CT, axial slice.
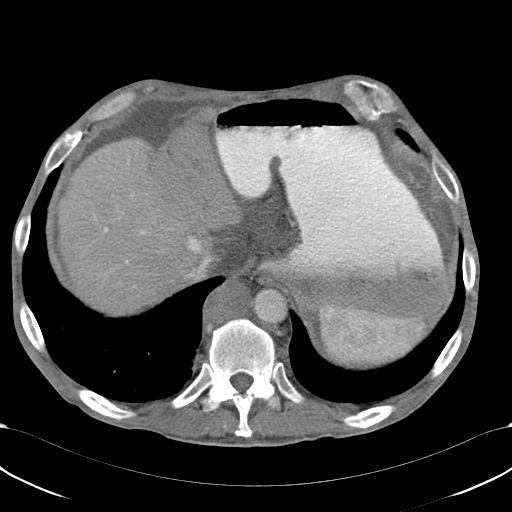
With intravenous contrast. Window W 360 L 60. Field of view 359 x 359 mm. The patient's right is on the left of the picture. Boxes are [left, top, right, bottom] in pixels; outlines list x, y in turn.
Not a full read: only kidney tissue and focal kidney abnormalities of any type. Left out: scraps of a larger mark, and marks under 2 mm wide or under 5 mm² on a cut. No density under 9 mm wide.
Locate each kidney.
This slice is about 6 cm above the level of the kidney and shows no kidney.
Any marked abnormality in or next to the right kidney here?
No.
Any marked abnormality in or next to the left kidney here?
No.